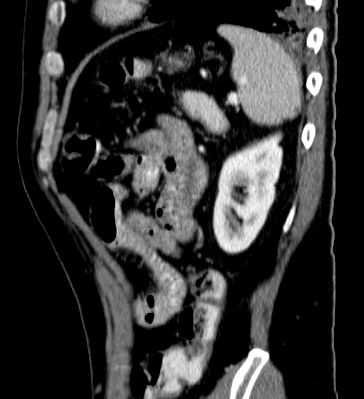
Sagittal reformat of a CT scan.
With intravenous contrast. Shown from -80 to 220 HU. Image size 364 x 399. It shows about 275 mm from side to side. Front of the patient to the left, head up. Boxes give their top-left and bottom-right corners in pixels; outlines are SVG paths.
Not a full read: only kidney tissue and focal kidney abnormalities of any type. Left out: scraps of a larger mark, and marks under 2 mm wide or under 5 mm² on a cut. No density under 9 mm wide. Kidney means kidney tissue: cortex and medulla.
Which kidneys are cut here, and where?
Left kidney x1=211 y1=133 x2=285 y2=256.
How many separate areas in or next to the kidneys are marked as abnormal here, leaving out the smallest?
None.
The left kidney shows no marked lesion here.